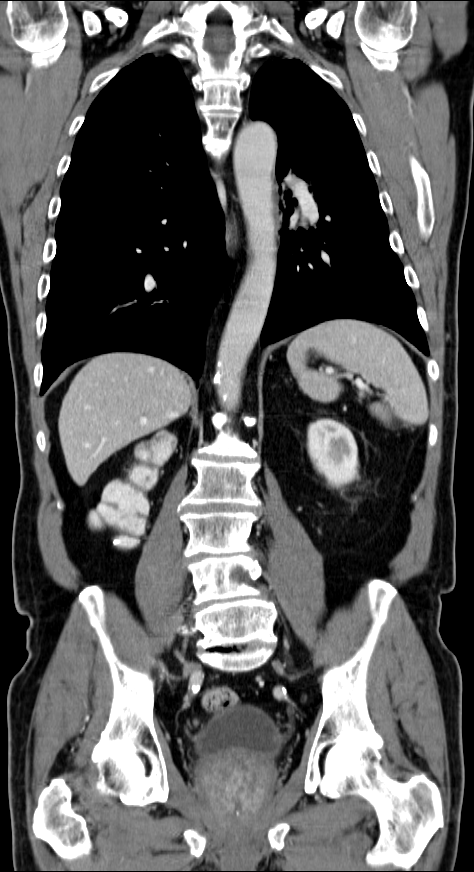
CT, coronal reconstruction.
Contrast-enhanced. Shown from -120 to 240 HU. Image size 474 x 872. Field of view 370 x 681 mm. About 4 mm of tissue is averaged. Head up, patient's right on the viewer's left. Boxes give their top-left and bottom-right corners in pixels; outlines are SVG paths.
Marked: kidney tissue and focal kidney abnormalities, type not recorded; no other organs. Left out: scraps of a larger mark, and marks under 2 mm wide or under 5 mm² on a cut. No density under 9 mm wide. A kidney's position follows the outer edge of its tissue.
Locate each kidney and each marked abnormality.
No right kidney on this image. Left kidney tissue: outline M318 419L337 420L345 425L352 432L357 445L358 475L349 484H345L343 486H335L331 484L316 468L310 456L308 449V428Z.
The left kidney shows no marked focal abnormality here.